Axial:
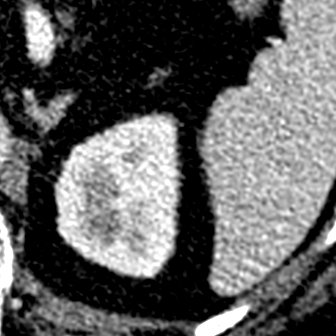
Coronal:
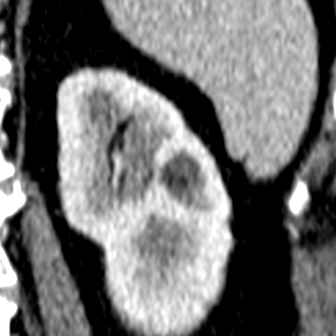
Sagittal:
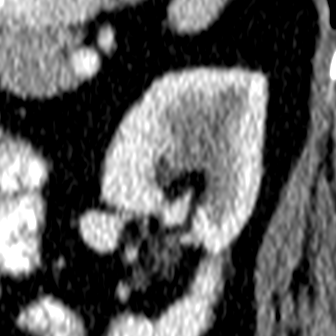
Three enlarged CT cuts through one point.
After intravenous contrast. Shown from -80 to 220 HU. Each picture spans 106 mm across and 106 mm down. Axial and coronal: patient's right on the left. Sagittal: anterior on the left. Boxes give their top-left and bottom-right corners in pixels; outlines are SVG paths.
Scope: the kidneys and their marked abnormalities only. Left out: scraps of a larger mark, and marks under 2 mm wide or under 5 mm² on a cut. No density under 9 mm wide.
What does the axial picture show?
Left kidney tissue: x1=52 y1=112 x2=184 y2=283; the slice crosses its upper pole.
| Finding | Site and notes | Size | Density | Location |
|---|---|---|---|---|
| abnormality, left kidney | posteromedial part | 12 by 11 mm | attenuation near 65 HU, lower than the kidney tissue beside it (about 155 HU) | x1=84 y1=206 x2=124 y2=242 |
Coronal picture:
Left kidney x1=54 y1=59 x2=237 y2=335.
| Finding | Site and notes | Size | Density | Location |
|---|---|---|---|---|
| abnormality, left kidney | upper pole | 16 by 12 mm | - | x1=81 y1=84 x2=124 y2=139 |
| abnormality, left kidney | lateral part | 15 by 15 mm | - | x1=156 y1=150 x2=208 y2=203 |
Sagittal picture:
Left kidney tissue: x1=98 y1=59 x2=272 y2=335 (cut off by the picture's edge).
| Finding | Site and notes | Size | Density | Location |
|---|---|---|---|---|
| area marked in the renal sinus, left kidney | only its edge is cut here; possibly part of the collecting system rather than a lesion | - | - | x1=149 y1=246 x2=182 y2=266 |
| abnormality, left kidney | posterior upper pole | 18 by 10 mm | - | x1=207 y1=85 x2=250 y2=141 |
The abnormality at x1=84 y1=206 x2=124 y2=242 (axial), x1=81 y1=84 x2=124 y2=139 (coronal) and x1=207 y1=85 x2=250 y2=141 (sagittal) is one and the same: left kidney, posteromedial upper pole, 12 x 12 x 16 mm (transverse x AP x craniocaudal).